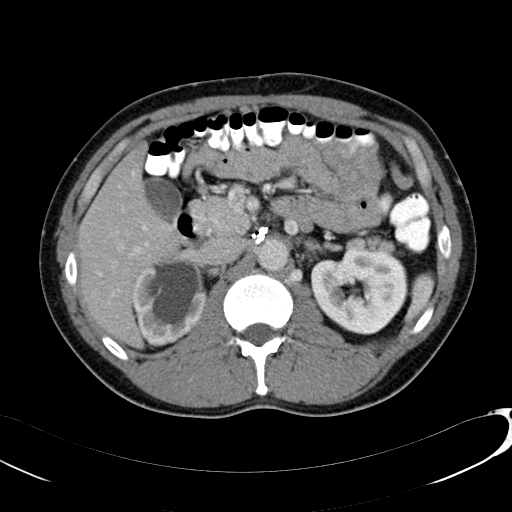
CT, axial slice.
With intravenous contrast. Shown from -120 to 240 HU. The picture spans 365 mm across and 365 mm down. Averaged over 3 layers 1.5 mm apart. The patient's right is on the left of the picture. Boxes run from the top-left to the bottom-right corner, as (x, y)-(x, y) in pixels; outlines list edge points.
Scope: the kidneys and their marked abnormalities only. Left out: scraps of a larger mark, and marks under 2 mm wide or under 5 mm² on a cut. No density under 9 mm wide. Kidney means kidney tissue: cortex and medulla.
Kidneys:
Right kidney (131, 265)-(207, 348). The left renal parenchyma is at (309, 246)-(409, 336).
No abnormality is recorded in either kidney on this cut.